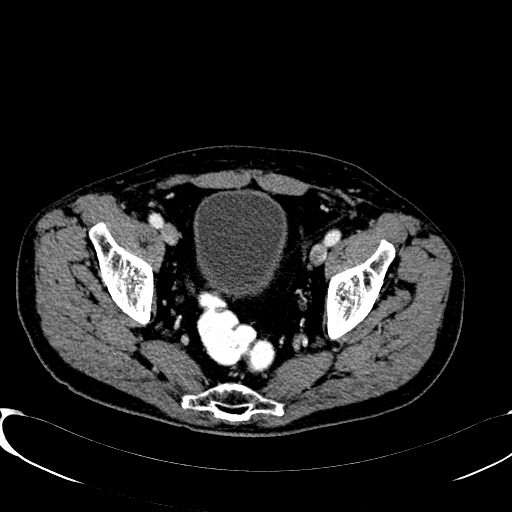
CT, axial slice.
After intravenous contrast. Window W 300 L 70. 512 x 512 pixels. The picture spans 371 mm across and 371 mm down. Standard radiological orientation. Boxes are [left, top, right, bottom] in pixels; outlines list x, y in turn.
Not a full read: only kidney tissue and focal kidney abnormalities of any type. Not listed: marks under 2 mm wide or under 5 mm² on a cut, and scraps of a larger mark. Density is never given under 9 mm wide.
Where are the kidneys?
The slice lies below the level of the kidneys, by about 14 cm; no kidney tissue is cut.
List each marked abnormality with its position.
None.